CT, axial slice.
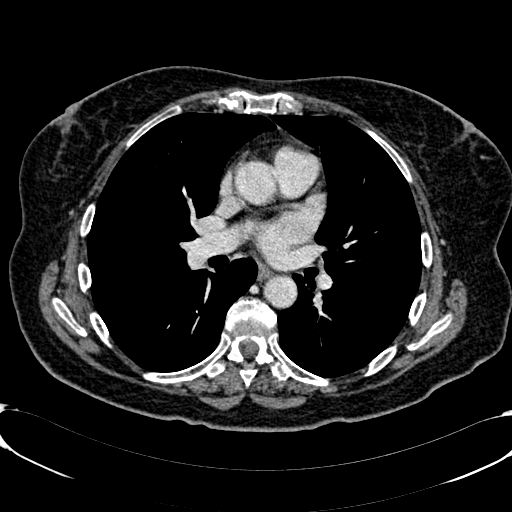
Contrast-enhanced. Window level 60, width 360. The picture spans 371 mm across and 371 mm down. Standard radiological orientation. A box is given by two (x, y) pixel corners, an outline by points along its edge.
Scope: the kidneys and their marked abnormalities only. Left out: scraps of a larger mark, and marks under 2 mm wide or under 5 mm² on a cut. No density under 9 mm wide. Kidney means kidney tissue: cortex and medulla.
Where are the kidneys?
No kidney is on this slice, which lies roughly 11 cm above the level of the kidneys.
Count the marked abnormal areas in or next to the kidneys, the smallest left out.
None.